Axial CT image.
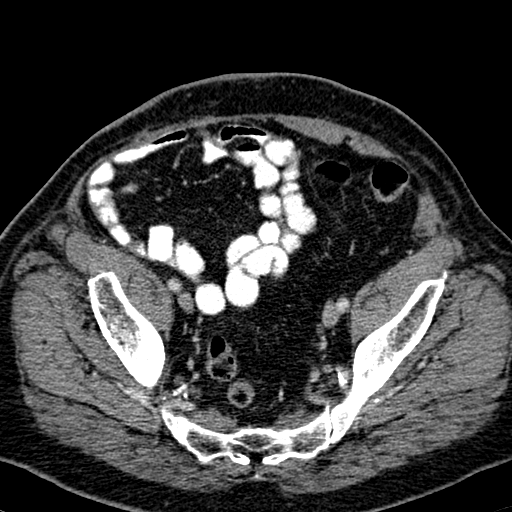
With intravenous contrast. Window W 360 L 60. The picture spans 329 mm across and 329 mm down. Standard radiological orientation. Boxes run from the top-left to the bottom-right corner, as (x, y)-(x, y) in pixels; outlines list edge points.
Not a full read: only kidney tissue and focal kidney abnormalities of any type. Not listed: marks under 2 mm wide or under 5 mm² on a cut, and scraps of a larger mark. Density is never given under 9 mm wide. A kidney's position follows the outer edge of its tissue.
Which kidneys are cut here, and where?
No kidney is on this slice, which lies about 10 cm below the level of the kidneys.
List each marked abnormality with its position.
None.